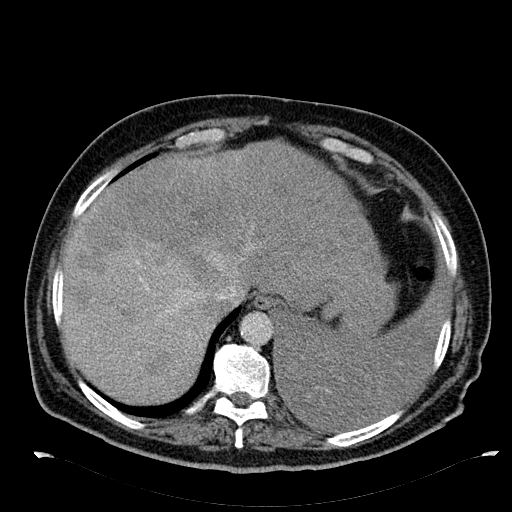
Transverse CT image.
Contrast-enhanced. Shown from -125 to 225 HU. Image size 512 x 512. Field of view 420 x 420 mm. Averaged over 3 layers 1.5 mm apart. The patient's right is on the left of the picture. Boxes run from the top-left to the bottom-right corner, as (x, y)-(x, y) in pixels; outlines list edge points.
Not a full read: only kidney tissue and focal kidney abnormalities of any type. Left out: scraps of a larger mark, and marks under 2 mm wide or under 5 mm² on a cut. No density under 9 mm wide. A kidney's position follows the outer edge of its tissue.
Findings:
No kidney is on this slice, which lies roughly 6 cm above the level of the kidneys.